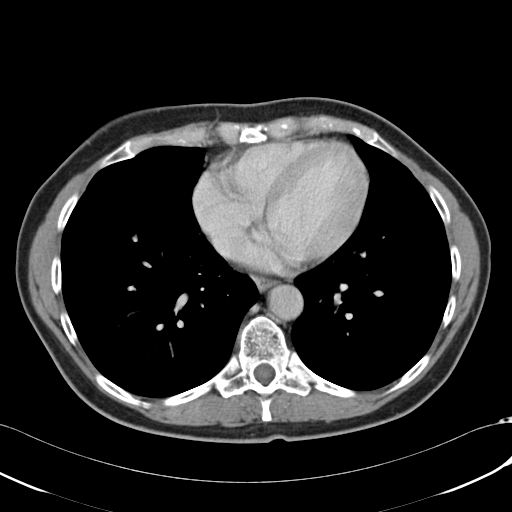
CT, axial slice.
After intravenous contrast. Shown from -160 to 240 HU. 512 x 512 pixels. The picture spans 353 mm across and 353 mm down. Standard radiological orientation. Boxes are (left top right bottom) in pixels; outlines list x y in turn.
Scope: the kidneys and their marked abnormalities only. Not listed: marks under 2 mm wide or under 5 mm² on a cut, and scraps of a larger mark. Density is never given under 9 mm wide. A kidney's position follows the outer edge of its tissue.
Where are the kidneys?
No kidney is on this slice, which lies about 8 cm above the level of the kidneys.
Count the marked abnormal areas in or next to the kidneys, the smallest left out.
None.